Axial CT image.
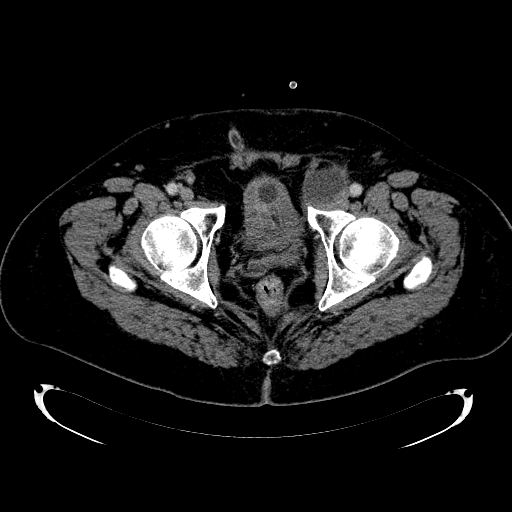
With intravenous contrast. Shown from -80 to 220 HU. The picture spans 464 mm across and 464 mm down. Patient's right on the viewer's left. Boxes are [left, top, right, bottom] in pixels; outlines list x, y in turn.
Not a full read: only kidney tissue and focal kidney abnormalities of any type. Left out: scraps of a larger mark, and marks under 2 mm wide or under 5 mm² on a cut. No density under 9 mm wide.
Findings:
No kidney is on this slice, which lies roughly 19 cm below the level of the kidneys.